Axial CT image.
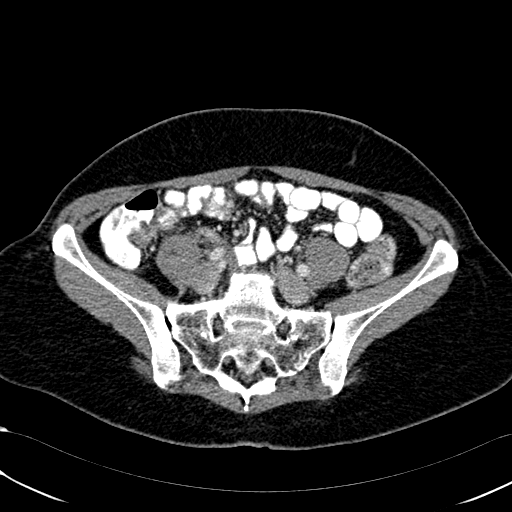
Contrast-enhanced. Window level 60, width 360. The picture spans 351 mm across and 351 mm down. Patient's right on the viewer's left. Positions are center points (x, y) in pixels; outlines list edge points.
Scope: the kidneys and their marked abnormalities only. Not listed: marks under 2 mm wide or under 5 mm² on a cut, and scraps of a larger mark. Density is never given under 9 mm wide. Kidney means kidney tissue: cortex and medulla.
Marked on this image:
The slice lies below the level of the kidneys, by roughly 7 cm; no kidney tissue is cut.